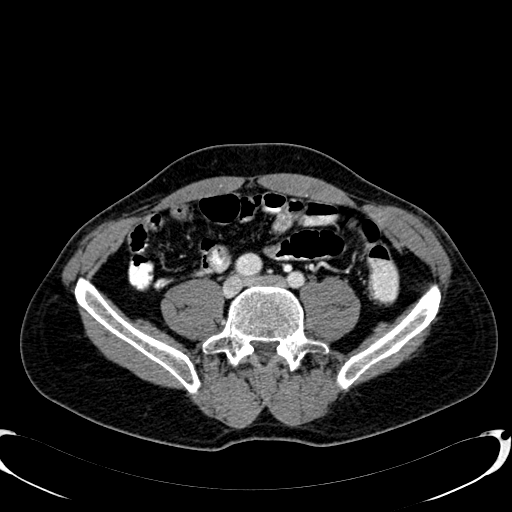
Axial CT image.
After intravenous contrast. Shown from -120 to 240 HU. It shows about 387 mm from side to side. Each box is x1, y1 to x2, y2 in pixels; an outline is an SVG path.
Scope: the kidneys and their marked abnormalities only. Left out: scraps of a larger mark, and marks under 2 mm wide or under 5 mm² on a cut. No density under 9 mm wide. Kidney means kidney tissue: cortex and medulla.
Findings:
This slice is roughly 9 cm below the level of the kidney and shows no kidney.